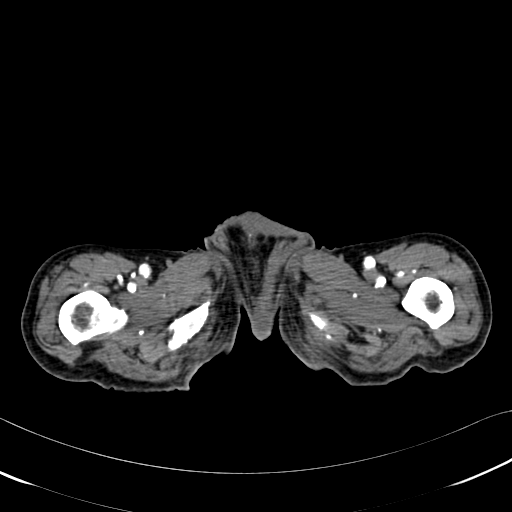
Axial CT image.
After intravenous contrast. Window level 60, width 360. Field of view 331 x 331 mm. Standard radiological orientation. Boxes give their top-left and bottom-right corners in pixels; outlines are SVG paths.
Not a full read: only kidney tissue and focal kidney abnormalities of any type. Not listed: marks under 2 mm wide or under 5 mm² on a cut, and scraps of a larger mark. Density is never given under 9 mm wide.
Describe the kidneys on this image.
The slice lies below the level of the kidneys, by roughly 26 cm; no kidney tissue is cut.